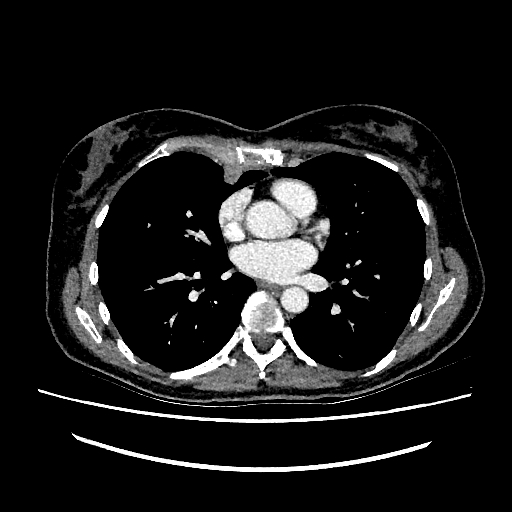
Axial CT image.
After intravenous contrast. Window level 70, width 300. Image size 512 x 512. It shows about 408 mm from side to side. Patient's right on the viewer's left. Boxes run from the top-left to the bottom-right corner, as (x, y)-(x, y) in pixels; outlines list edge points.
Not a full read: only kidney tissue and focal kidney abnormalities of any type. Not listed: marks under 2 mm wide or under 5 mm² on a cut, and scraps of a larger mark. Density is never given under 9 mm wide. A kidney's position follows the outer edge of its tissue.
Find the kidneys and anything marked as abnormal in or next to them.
This slice is roughly 11 cm above the level of the kidneys and shows no kidney.